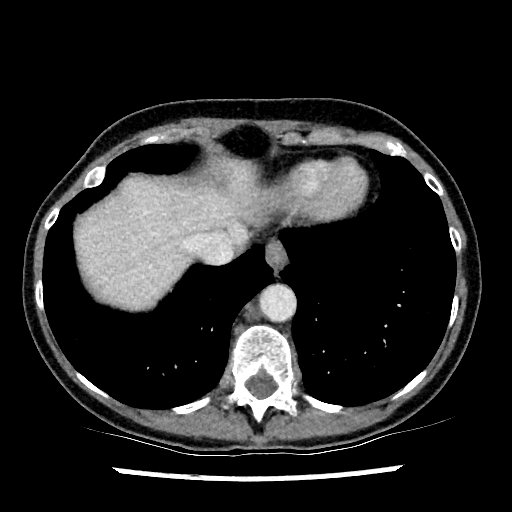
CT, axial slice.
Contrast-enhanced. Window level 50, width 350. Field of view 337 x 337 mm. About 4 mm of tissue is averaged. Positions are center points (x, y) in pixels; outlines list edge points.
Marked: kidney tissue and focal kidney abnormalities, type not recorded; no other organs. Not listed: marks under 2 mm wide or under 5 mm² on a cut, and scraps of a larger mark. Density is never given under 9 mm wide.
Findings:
The slice lies above the level of the kidneys, by about 3 cm; no kidney tissue is cut.